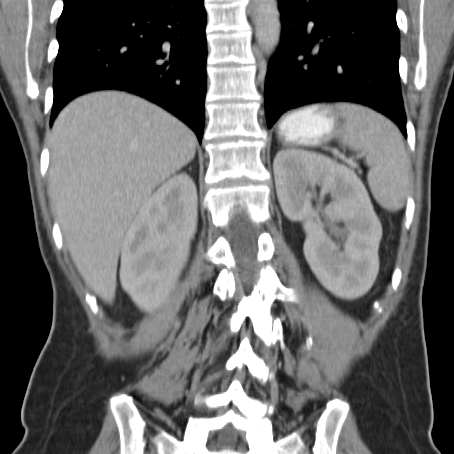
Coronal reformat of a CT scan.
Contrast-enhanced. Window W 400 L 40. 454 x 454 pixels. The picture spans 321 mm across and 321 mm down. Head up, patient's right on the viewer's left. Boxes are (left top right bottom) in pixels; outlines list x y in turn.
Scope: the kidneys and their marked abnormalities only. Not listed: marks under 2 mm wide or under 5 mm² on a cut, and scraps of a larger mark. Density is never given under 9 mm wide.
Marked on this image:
Right kidney (118 171 199 314). Left kidney (271 148 384 302).
No focal abnormality is recorded in either kidney on this cut.